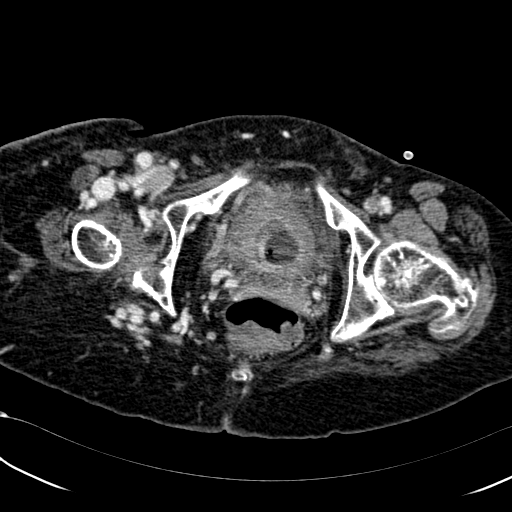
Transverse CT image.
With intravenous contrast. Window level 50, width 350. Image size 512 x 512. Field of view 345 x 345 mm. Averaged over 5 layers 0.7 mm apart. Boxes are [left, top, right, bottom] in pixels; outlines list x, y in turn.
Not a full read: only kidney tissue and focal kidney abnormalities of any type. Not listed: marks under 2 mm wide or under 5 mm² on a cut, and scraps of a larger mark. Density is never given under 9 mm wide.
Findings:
The slice lies below the level of the kidney, by about 19 cm; no kidney tissue is cut.